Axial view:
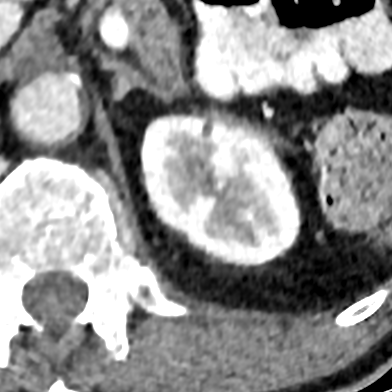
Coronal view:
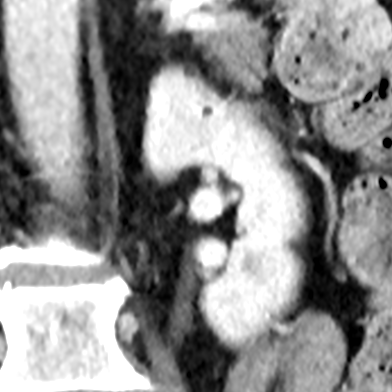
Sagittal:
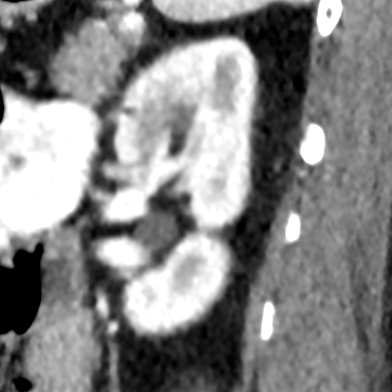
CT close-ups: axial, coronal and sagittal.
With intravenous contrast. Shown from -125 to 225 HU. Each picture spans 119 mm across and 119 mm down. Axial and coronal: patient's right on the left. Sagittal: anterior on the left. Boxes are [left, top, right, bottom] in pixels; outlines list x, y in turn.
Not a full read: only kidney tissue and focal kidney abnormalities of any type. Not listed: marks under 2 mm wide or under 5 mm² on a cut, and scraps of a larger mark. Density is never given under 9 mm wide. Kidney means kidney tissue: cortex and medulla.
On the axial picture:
Left kidney [137, 112, 302, 270], cut through its upper third.
- 6 by 3 mm focal lesion of the left kidney, anterior part, at [200, 117, 215, 139].
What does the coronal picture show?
Left kidney [140, 65, 308, 348].
Left renal focal lesion, at [182, 64, 199, 80]; under 5 mm on this cut.
Focal lesion of the left kidney, at [200, 105, 214, 120]; under 5 mm on this cut.
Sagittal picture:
The left renal parenchyma is at [110, 32, 260, 339].
- The left kidney has a focal lesion of 7 by 4 mm, anterior upper third, at [115, 105, 140, 121].
The focal lesion at [200, 117, 215, 139] (axial), [200, 105, 214, 120] (coronal) and [115, 105, 140, 121] (sagittal) is one and the same: left kidney, anterior upper third, 3 x 6 x 4 mm (transverse x AP x craniocaudal).